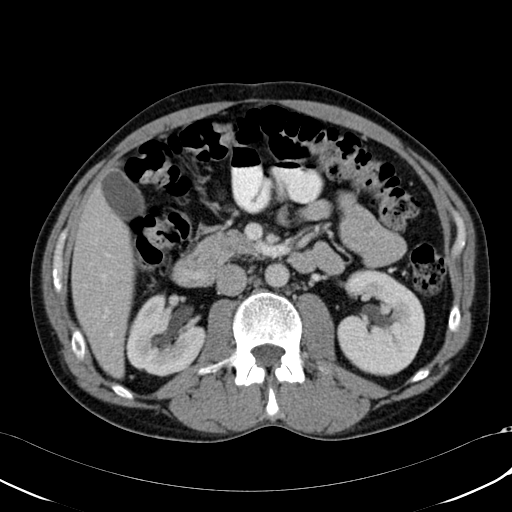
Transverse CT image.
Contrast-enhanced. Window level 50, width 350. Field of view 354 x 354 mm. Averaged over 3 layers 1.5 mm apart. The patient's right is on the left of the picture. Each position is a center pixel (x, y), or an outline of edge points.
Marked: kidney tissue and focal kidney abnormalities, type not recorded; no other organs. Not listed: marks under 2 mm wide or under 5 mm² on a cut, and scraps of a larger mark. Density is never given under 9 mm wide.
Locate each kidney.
Right kidney tissue: outline (158, 295) (162, 295) (165, 298) (164, 307) (161, 314) (162, 323) (166, 326) (166, 329) (165, 331) (159, 334) (154, 334) (152, 337) (149, 338) (151, 348) (154, 348) (158, 352) (160, 352) (172, 347) (185, 333) (192, 328) (201, 328) (205, 331) (205, 341) (195, 359) (186, 367) (171, 374) (168, 374) (166, 376) (155, 375) (148, 372) (145, 369) (137, 368) (131, 363) (127, 351) (128, 339) (138, 312) (151, 298); the slice crosses its mid portion. Left kidney tissue: outline (365, 271) (382, 273) (394, 279) (410, 291) (420, 302) (423, 316) (425, 318) (425, 332) (423, 334) (422, 342) (419, 346) (415, 357) (407, 367) (395, 374) (377, 375) (366, 372) (355, 366) (346, 357) (338, 339) (339, 325) (345, 318) (350, 316) (358, 317) (361, 319) (366, 326) (366, 329) (371, 334) (374, 332) (387, 331) (391, 328) (393, 323) (392, 317) (396, 311) (392, 304) (374, 295) (367, 293) (353, 295) (348, 291) (347, 281) (349, 278) (355, 273), at the level of its mid portion.
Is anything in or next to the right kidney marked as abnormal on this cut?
No. No focal abnormality is marked in the right kidney on this image.
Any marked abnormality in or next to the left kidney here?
No. No focal abnormality is marked in the left kidney on this image.